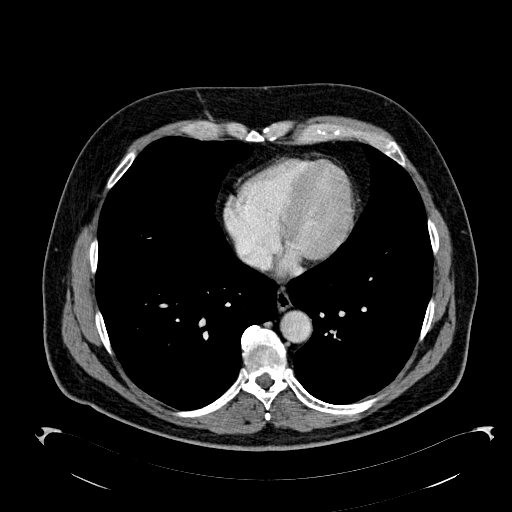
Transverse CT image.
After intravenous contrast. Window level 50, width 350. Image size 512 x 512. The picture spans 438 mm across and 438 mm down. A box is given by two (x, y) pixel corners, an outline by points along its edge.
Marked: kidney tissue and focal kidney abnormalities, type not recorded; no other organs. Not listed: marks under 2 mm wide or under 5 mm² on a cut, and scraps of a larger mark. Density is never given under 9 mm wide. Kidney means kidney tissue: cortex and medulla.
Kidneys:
No kidney is on this slice, which lies about 10 cm above the level of the kidneys.